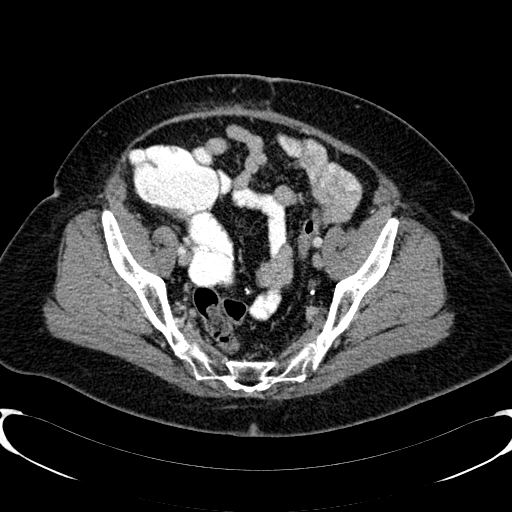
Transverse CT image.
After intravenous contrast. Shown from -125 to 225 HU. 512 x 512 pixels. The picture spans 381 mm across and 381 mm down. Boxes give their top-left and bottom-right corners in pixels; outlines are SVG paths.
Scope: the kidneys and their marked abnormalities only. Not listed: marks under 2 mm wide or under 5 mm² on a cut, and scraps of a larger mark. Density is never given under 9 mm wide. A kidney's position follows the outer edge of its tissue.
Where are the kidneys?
The slice lies below the level of the kidneys, by about 10 cm; no kidney tissue is cut.
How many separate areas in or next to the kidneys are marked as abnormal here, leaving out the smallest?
None.